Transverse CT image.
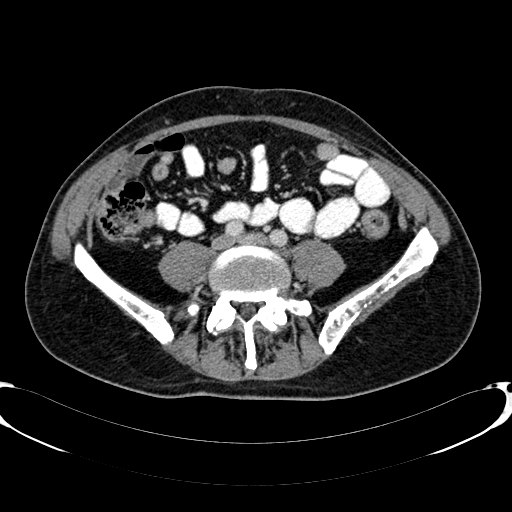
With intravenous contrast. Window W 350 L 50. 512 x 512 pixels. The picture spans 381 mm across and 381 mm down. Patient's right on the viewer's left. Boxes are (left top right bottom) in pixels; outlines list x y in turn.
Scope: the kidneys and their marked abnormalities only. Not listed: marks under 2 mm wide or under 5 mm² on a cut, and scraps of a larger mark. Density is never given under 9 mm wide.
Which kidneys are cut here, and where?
The slice lies below the level of the kidneys, by roughly 5 cm; no kidney tissue is cut.
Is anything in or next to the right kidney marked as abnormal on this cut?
No.
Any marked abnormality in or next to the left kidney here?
No.